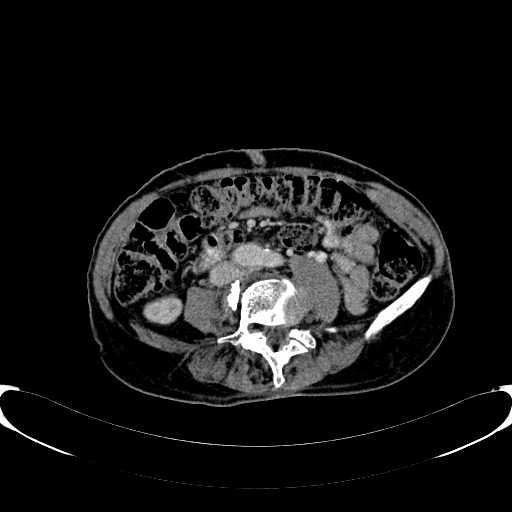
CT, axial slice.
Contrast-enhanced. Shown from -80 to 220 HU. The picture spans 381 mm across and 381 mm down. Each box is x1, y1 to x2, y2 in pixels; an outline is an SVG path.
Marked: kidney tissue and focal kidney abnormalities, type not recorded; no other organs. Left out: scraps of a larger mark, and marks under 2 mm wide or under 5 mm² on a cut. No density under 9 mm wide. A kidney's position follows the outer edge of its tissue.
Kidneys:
Right kidney tissue: x1=141 y1=294 x2=185 y2=327, at the level of its lower third. The left kidney is not seen on this cut.